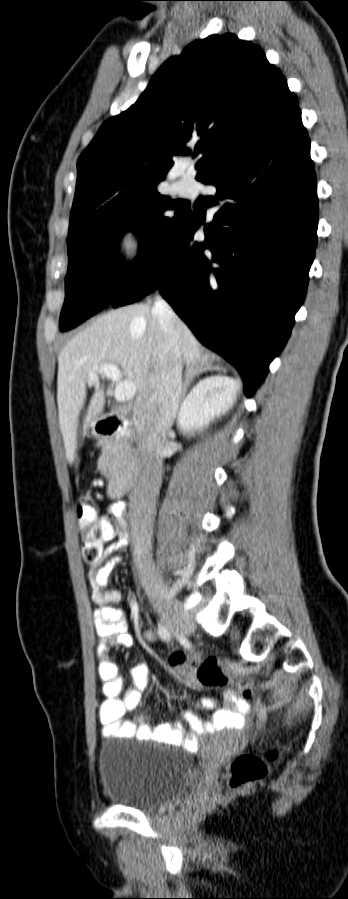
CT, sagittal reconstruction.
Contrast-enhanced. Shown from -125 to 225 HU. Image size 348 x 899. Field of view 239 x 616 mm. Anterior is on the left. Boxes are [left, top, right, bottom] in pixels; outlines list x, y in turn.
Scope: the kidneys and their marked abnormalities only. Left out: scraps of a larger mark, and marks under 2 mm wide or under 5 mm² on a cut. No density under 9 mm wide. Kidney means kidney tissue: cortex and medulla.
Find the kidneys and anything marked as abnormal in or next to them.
Right kidney [176, 372, 241, 434].
The right kidney shows no marked focal abnormality here.